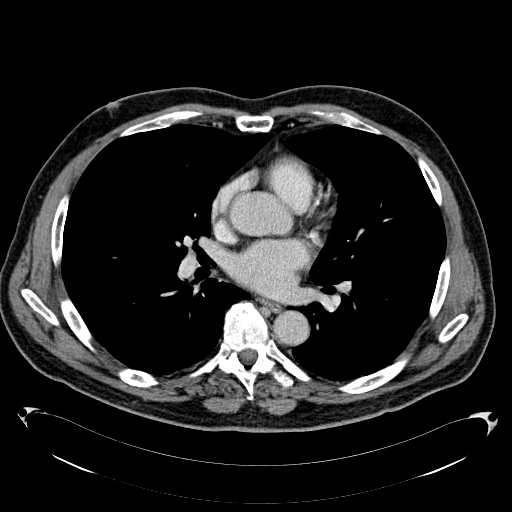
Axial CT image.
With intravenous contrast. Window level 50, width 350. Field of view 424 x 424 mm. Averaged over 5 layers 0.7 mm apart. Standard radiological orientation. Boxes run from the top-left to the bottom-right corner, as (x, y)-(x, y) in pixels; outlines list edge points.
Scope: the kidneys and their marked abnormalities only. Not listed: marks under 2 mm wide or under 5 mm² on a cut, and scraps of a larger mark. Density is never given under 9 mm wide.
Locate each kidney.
This slice is about 13 cm above the level of the kidney and shows no kidney.
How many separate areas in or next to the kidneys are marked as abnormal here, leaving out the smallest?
None.